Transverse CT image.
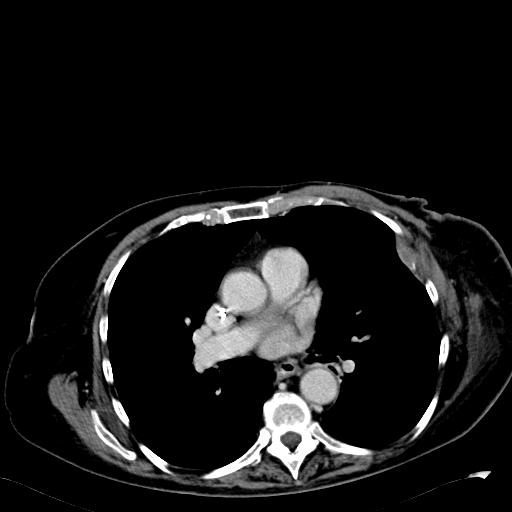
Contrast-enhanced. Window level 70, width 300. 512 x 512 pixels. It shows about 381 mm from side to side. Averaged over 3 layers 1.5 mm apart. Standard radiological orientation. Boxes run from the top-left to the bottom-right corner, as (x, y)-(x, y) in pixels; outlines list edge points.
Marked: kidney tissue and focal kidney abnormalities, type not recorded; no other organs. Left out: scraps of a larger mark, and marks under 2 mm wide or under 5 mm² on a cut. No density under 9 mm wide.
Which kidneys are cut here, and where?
This slice is about 10 cm above the level of the kidneys and shows no kidney.
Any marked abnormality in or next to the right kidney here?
No.
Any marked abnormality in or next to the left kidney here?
No.